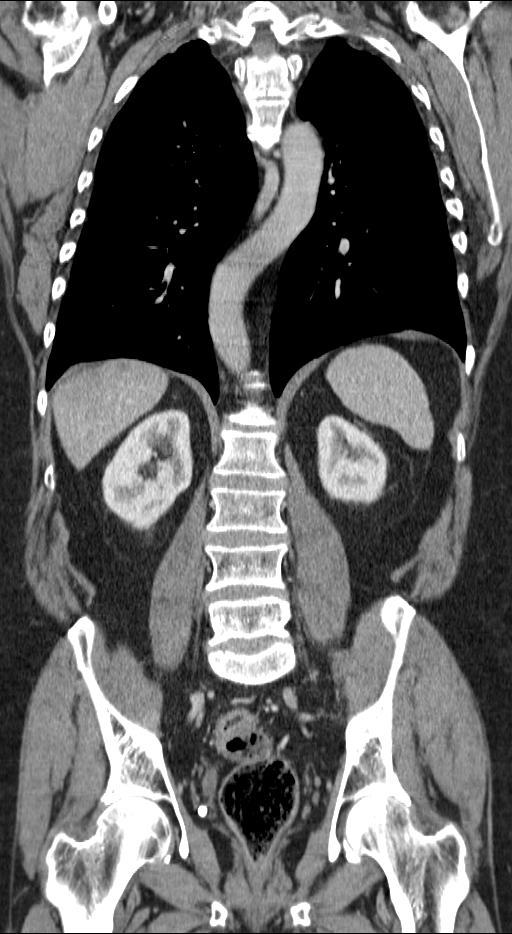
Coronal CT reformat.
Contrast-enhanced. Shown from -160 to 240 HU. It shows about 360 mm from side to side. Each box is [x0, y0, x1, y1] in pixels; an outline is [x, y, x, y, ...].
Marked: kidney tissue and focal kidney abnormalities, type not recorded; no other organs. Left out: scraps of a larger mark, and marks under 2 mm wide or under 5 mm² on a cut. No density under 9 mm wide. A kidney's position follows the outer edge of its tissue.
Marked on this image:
Right kidney tissue: [101, 408, 194, 535]. Left kidney tissue: [315, 412, 389, 504].
The left kidney shows no marked lesion here.